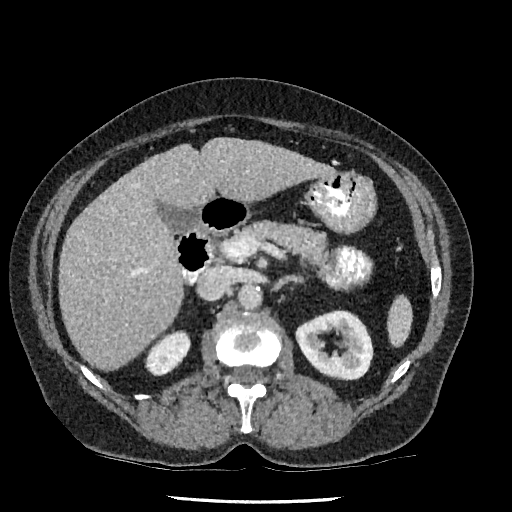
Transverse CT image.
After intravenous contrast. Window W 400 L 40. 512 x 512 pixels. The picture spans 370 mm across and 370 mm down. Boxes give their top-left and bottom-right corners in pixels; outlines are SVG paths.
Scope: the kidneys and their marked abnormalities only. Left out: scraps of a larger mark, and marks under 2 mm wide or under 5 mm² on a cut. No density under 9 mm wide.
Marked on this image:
Right kidney tissue: outline M175 332H185L189 335L190 347L188 351L177 364L176 367L170 371L162 374H154L150 372L147 366V357L150 352L160 341Z; the slice crosses its upper pole. Left kidney tissue: outline M337 311H345L351 313L360 320L366 330L373 348L370 364L366 372L357 379H345L330 376L329 374H326L318 370L309 362L300 344L297 342L296 332L298 328L314 319L326 317L330 313Z.
No abnormality is recorded in either kidney on this cut.